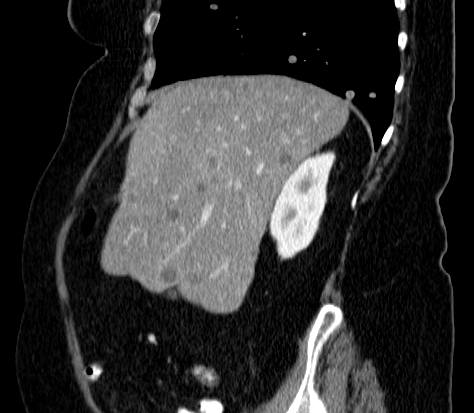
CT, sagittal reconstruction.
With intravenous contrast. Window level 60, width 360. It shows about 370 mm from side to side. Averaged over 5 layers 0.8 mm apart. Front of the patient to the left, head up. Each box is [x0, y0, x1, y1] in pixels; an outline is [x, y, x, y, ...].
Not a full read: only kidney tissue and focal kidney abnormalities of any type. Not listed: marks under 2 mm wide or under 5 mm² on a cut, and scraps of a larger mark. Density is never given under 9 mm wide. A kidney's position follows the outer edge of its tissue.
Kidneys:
Right kidney tissue: outline [323, 154, 333, 154, 334, 163, 329, 173, 329, 181, 326, 186, 326, 202, 323, 214, 319, 221, 319, 226, 316, 230, 314, 238, 305, 249, 299, 251, 291, 257, 283, 257, 279, 253, 278, 245, 273, 238, 270, 230, 271, 216, 276, 202, 278, 200, 285, 182, 297, 168, 306, 159].
The right kidney shows no marked focal abnormality here.